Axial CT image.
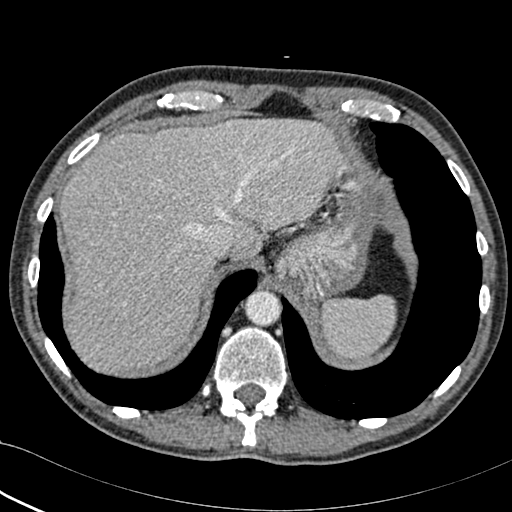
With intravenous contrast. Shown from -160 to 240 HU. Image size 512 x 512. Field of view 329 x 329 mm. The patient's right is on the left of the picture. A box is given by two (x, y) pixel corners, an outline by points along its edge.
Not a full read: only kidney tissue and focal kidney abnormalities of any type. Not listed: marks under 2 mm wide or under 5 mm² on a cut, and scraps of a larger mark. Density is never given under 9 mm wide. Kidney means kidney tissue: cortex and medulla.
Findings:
No kidney is on this slice, which lies roughly 3 cm above the level of the kidney.